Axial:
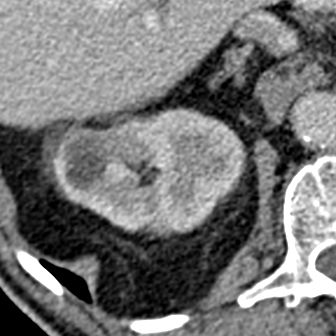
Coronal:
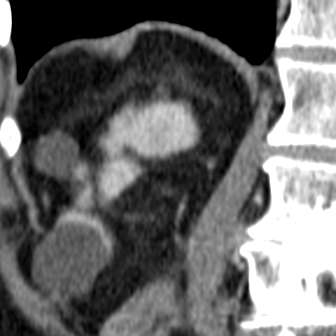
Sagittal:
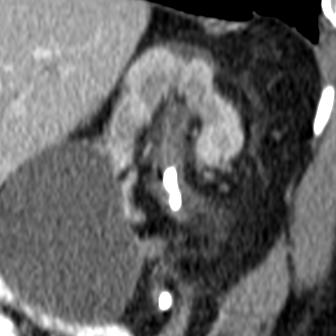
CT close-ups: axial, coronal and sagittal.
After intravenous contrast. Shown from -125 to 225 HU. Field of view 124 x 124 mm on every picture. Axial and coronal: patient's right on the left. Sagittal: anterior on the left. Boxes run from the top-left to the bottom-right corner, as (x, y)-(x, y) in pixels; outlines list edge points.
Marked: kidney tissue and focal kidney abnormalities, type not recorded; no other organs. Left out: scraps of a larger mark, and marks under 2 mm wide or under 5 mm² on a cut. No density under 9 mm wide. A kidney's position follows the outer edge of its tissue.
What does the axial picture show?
Right kidney tissue: outline (168, 111) (196, 111) (212, 120) (219, 120) (238, 135) (245, 149) (245, 170) (233, 194) (226, 204) (221, 208) (216, 209) (207, 220) (183, 232) (171, 232) (163, 229) (157, 223) (148, 223) (142, 227) (115, 227) (110, 225) (101, 216) (85, 211) (66, 195) (65, 189) (61, 187) (56, 173) (56, 157) (54, 153) (56, 151) (56, 142) (58, 137) (66, 129) (71, 129) (77, 125) (88, 125) (90, 127) (112, 127) (122, 122) (136, 120) (146, 115) (166, 113).
29 x 11 mm abnormality of the right kidney, outline (59, 120) (65, 120) (67, 122) (72, 123) (72, 126) (58, 138) (58, 141) (56, 143) (56, 152) (54, 154) (56, 156) (56, 172) (58, 174) (61, 186) (65, 188) (65, 196) (62, 199) (58, 196) (58, 194) (51, 189) (51, 180) (49, 178) (45, 178) (40, 171) (40, 160) (43, 157) (42, 151) (44, 149) (44, 145) (42, 143) (42, 139) (46, 133) (47, 127) (52, 122) (57, 122); attenuation near 5 HU, lower than the kidney tissue beside it (about 95 HU). The right kidney has an abnormality of 23 x 18 mm, lateral part, at (61, 130)-(112, 194); mean about 15 HU, darker than the nearby kidney tissue (about 80 HU). The right kidney has an abnormality of 8 x 6 mm, posterior part, at (133, 223)-(160, 242).
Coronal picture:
Right kidney tissue: outline (170, 103) (177, 103) (186, 108) (194, 121) (193, 146) (184, 151) (161, 153) (148, 157) (144, 166) (139, 170) (139, 175) (124, 188) (116, 199) (103, 201) (99, 205) (94, 214) (103, 222) (107, 230) (107, 236) (100, 234) (93, 226) (80, 222) (58, 224) (57, 223) (61, 214) (64, 213) (77, 200) (79, 194) (84, 189) (79, 172) (80, 165) (90, 164) (99, 159) (104, 154) (98, 150) (103, 136) (109, 130) (106, 126) (107, 121) (120, 111) (133, 112) (150, 104).
Abnormality of the right kidney, 33 x 25 mm, at (31, 220)-(111, 304). Abnormality of the right kidney, lateral part, 19 x 17 mm, at (32, 126)-(82, 181). Right renal abnormality, at (131, 97)-(159, 109). Right renal abnormality, at (153, 85)-(172, 97).
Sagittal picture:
Right kidney tissue: outline (161, 42) (180, 42) (186, 46) (199, 46) (211, 56) (215, 89) (226, 102) (235, 108) (239, 115) (243, 128) (242, 145) (240, 150) (234, 155) (233, 163) (230, 168) (222, 172) (215, 172) (208, 168) (197, 148) (197, 142) (204, 125) (203, 119) (179, 91) (171, 91) (167, 93) (157, 110) (154, 122) (149, 123) (140, 132) (130, 162) (122, 178) (118, 180) (113, 163) (101, 155) (99, 149) (107, 140) (106, 133) (110, 126) (115, 103) (120, 91) (124, 88) (124, 81) (129, 71) (145, 47) (155, 46).
Abnormality of the right kidney, outline (95, 136) (108, 137) (100, 151) (103, 155) (108, 157) (115, 166) (121, 210) (134, 222) (131, 228) (136, 234) (136, 250) (142, 262) (129, 302) (124, 313) (120, 316) (120, 325) (115, 327) (81, 327) (71, 325) (59, 318) (46, 318) (42, 315) (36, 314) (13, 296) (0, 271) (0, 192) (2, 189) (7, 187) (9, 174) (22, 161) (39, 155) (41, 149) (43, 148) (51, 148) (56, 144) (67, 144) (72, 140) (90, 140); partly outside the picture. Right renal abnormality, posterior part, at (224, 97)-(242, 109).
Axial (133, 223)-(160, 242), coronal (131, 97)-(159, 109) and sagittal (224, 97)-(242, 109) show the same abnormality: right kidney, 8 x 6 mm on the axial cut.